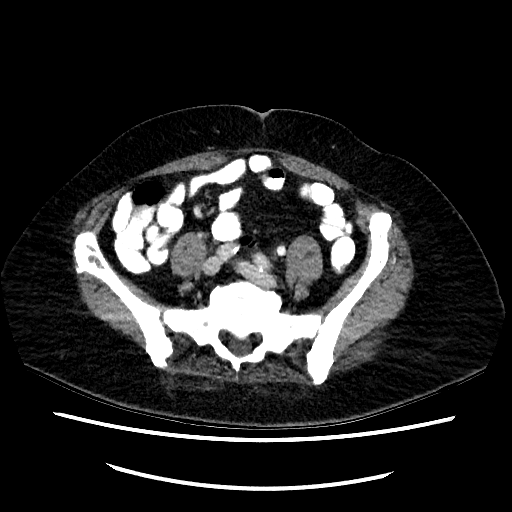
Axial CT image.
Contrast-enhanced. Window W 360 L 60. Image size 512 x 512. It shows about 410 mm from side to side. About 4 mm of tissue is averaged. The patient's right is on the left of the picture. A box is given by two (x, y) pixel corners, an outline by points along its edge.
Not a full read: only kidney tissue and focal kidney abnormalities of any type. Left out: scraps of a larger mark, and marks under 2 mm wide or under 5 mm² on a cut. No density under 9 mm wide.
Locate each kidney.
The slice lies below the level of the kidneys, by less than 3 cm; no kidney tissue is cut.
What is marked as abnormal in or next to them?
None.